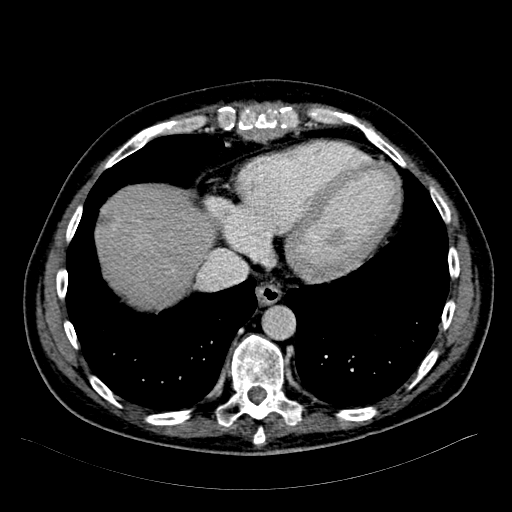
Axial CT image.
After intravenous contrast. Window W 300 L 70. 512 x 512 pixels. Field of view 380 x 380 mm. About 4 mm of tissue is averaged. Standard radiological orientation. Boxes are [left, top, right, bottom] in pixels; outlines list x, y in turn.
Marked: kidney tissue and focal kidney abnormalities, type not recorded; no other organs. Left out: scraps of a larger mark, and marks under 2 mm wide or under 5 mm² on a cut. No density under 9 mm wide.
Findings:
The slice lies above the level of the kidneys, by about 6 cm; no kidney tissue is cut.